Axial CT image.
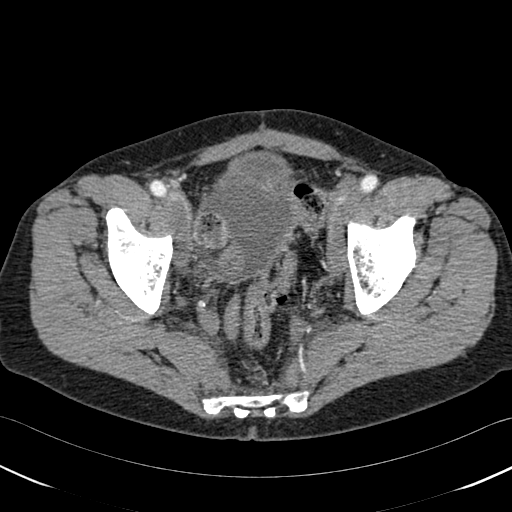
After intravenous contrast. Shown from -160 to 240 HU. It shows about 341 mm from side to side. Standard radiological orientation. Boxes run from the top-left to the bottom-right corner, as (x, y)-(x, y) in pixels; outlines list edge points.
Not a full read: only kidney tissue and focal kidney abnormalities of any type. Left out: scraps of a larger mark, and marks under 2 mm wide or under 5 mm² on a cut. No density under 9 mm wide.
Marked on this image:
The slice lies below the level of the kidneys, by about 15 cm; no kidney tissue is cut.